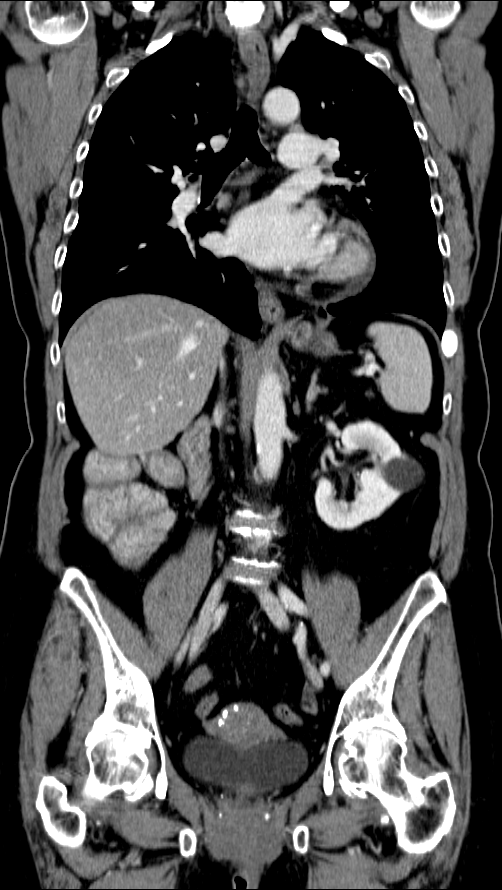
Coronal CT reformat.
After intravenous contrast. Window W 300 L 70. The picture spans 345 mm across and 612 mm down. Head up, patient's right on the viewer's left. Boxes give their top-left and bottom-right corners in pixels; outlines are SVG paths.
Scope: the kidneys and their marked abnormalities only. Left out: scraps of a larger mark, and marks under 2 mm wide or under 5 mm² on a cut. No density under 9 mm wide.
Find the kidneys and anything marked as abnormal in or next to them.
The right kidney is absent. Left kidney tissue: outline M359 421H372L381 425L394 439L403 452L402 456H396L389 462L384 463L380 468L381 474L387 483L398 491H400L401 495L375 519H369L351 529H337L331 527L325 522L317 511L316 487L321 479L331 480L336 487L335 500L337 502H352L358 498L359 489L362 483V472L368 469H372L374 466L367 461V450L349 449L345 447L342 441V435L344 429L347 426Z.
- Focal abnormality of the left kidney, lateral part, 30 x 28 mm, at x1=379 y1=451 x2=425 y2=494; mean about 10 HU, darker than the nearby kidney tissue (about 175 HU).